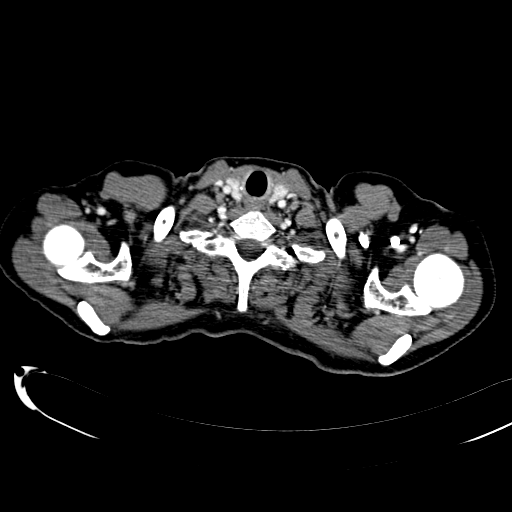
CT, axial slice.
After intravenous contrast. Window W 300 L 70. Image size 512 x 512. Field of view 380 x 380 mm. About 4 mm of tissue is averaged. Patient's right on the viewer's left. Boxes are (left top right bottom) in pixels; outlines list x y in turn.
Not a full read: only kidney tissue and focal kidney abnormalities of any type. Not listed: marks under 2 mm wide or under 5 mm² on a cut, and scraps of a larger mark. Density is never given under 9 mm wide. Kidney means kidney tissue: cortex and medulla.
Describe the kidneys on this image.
This slice is roughly 25 cm above the level of the kidneys and shows no kidney.